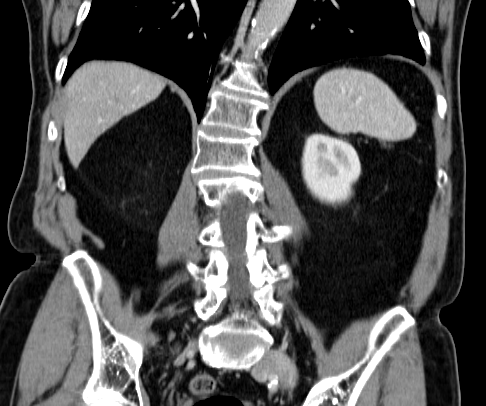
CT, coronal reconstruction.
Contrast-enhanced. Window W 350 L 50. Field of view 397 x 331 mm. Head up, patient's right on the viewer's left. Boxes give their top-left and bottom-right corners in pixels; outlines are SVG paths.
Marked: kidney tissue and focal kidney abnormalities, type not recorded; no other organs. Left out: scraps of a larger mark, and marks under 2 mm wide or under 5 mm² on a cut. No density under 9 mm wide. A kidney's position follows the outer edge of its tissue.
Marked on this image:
The right kidney is not seen on this cut. Left kidney tissue: x1=300 y1=131 x2=363 y2=204.
The left kidney shows no marked lesion here.